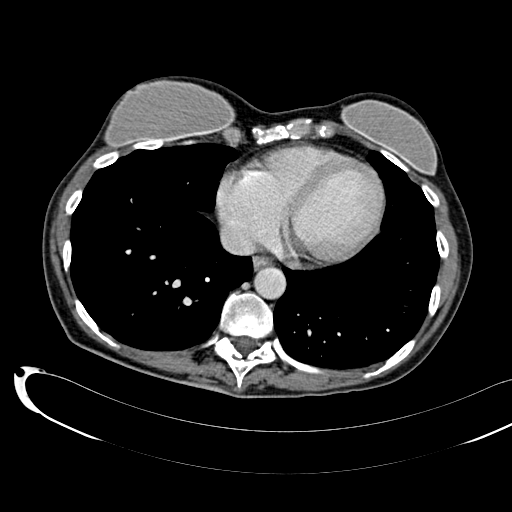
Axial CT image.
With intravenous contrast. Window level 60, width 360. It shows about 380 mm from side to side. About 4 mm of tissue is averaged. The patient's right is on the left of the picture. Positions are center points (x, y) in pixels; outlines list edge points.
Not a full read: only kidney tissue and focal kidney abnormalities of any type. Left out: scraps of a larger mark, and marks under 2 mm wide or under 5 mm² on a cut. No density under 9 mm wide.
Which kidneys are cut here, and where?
No kidney is on this slice, which lies roughly 5 cm above the level of the kidneys.
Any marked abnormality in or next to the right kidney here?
No.
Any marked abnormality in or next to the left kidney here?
No.